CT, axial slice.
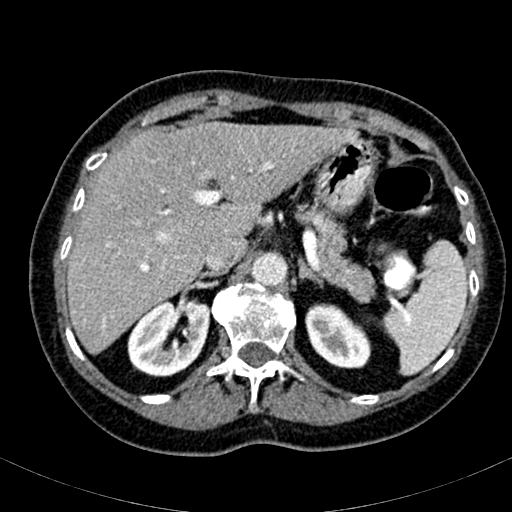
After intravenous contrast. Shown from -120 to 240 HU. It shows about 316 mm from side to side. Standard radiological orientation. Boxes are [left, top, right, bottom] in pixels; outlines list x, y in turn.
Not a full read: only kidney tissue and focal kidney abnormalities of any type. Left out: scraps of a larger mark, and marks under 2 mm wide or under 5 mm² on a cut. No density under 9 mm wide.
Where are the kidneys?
Right kidney [127, 301, 211, 378]. Left kidney [304, 304, 371, 370], cut through its upper third.
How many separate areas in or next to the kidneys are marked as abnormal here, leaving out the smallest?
None.
No focal abnormality is marked in either kidney on this image.